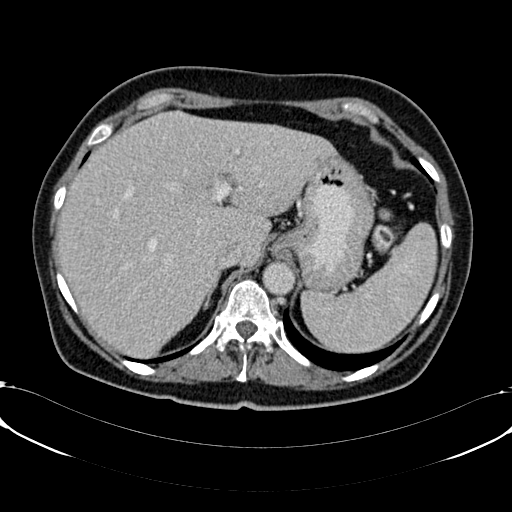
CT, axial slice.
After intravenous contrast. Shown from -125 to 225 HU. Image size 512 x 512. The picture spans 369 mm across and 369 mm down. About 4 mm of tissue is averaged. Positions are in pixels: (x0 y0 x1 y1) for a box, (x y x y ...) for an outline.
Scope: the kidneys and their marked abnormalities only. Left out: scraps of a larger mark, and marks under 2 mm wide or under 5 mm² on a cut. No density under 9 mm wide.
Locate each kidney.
The slice lies above the level of the kidneys, by less than 3 cm; no kidney tissue is cut.
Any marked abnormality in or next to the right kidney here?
No.
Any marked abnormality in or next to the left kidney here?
No.